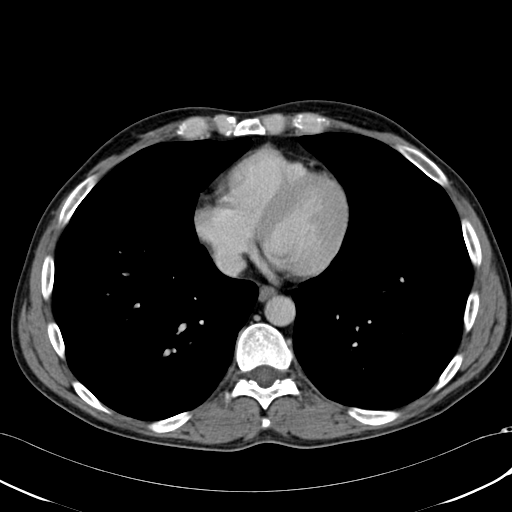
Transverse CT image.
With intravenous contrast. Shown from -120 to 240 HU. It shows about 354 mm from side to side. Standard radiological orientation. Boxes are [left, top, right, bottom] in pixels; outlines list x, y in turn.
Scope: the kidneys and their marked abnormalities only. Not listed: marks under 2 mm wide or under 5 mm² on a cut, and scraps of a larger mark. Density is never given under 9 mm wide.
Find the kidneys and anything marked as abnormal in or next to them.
No kidney is on this slice, which lies roughly 9 cm above the level of the kidneys.